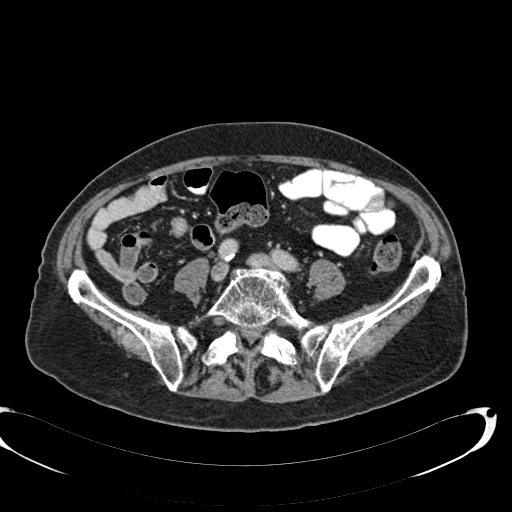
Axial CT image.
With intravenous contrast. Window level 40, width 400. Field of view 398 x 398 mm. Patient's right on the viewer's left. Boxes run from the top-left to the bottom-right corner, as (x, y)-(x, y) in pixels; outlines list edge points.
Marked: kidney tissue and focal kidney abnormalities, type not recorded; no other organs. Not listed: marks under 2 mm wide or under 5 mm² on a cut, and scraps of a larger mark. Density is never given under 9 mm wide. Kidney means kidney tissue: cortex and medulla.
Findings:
The slice lies below the level of the kidneys, by about 6 cm; no kidney tissue is cut.